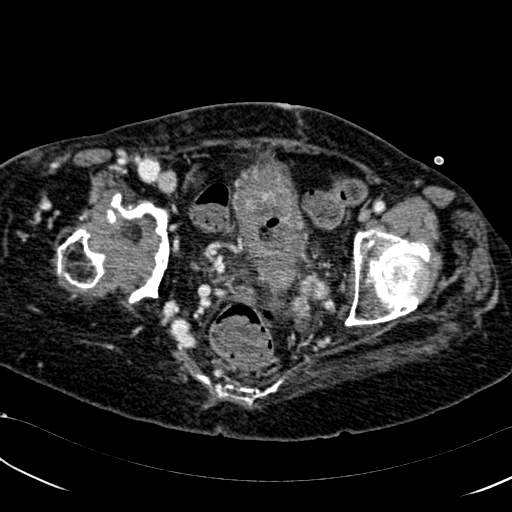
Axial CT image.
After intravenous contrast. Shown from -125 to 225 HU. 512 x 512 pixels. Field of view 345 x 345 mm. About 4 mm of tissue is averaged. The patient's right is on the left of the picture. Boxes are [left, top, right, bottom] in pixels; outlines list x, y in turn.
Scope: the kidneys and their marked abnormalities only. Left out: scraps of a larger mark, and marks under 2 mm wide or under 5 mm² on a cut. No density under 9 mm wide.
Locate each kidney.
The slice lies below the level of the kidney, by roughly 16 cm; no kidney tissue is cut.
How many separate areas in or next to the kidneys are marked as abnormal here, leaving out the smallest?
None.